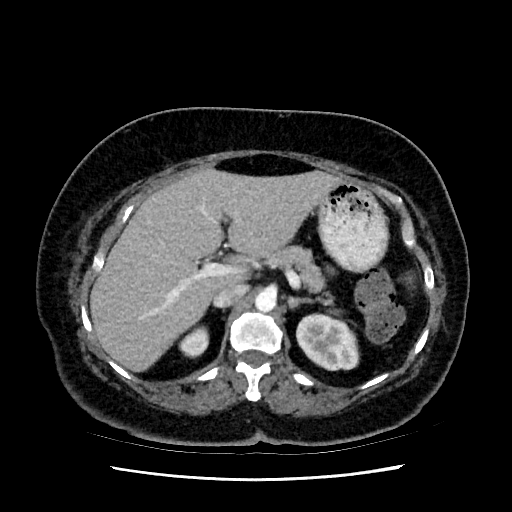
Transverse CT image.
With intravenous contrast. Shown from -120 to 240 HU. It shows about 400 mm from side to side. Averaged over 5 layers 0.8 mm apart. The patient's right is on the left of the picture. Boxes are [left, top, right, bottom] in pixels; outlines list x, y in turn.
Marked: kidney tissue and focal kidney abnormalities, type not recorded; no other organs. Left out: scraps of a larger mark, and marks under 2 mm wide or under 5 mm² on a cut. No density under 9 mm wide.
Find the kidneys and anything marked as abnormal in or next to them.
The right renal parenchyma is at [177, 324, 211, 359]; the slice crosses its upper pole. Left kidney tissue: [295, 312, 362, 372]; the slice crosses its upper pole.
No abnormality is recorded in either kidney on this cut.